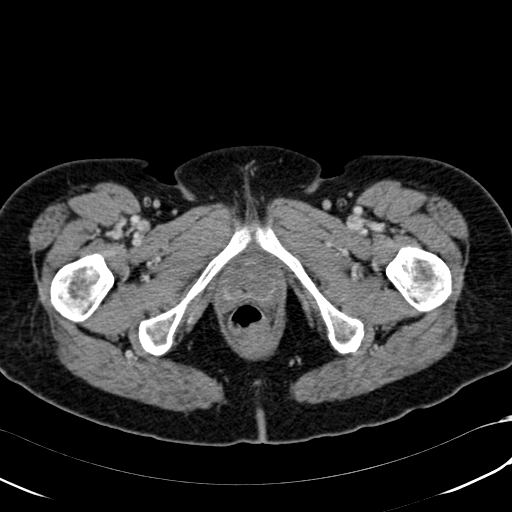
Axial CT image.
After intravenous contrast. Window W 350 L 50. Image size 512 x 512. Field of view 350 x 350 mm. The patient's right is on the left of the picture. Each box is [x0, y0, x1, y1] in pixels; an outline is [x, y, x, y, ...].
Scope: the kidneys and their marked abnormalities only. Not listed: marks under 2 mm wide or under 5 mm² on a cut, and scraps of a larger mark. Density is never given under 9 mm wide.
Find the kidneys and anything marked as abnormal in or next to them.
The slice lies below the level of the kidneys, by roughly 20 cm; no kidney tissue is cut.